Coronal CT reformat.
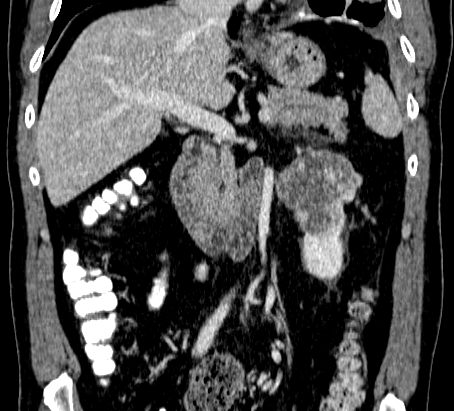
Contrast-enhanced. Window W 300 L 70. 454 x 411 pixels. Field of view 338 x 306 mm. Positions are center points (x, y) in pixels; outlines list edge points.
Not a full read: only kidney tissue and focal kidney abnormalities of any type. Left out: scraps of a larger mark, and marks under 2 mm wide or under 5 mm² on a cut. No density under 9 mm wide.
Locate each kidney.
The right kidney is not seen on this cut. Left kidney tissue: outline (343, 224) (344, 232) (341, 237) (343, 241) (343, 249) (342, 259) (340, 262) (344, 270) (335, 276) (318, 276) (314, 274) (307, 269) (303, 261) (304, 238) (315, 237) (322, 240) (328, 239) (337, 234).
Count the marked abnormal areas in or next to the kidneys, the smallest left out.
One.
- Abnormality of the left kidney, 69 by 64 mm, outline (307, 149) (328, 149) (330, 151) (343, 155) (351, 163) (354, 170) (359, 175) (362, 176) (363, 183) (356, 189) (353, 198) (342, 205) (344, 214) (342, 227) (336, 236) (328, 240) (305, 238) (300, 228) (300, 225) (295, 220) (295, 215) (284, 204) (278, 201) (278, 189) (275, 185) (274, 174) (280, 171) (284, 171) (285, 168) (298, 155) (303, 153); about 65 HU inside, lower than the kidney tissue beside it (about 155 HU).